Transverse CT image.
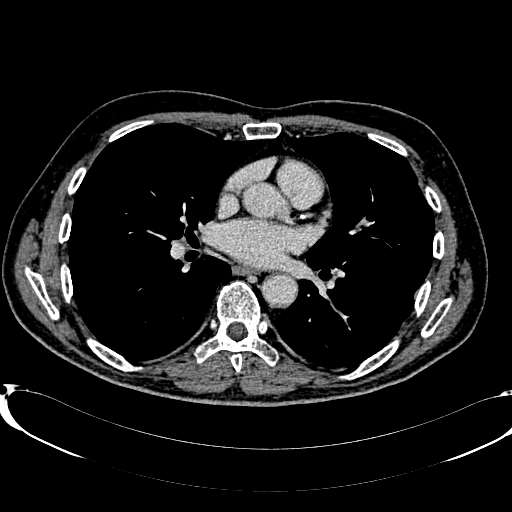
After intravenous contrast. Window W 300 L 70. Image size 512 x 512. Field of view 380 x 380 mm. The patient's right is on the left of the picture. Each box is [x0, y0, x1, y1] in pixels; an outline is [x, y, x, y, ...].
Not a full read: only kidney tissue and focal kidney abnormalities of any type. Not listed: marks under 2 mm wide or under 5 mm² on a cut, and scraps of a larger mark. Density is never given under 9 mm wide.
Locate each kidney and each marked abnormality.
The slice lies above the level of the kidney, by roughly 17 cm; no kidney tissue is cut.